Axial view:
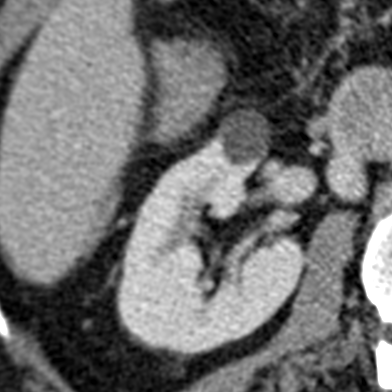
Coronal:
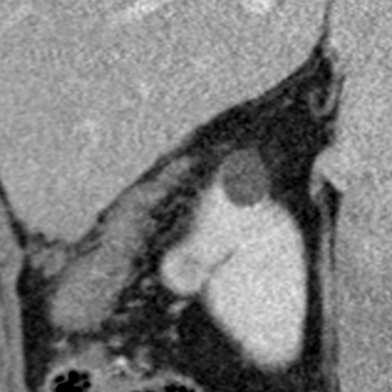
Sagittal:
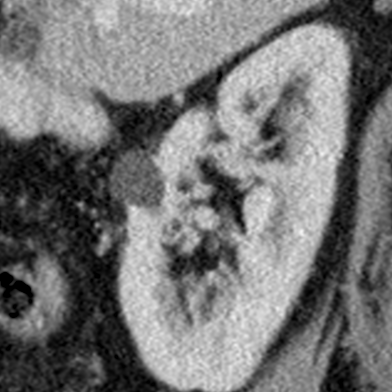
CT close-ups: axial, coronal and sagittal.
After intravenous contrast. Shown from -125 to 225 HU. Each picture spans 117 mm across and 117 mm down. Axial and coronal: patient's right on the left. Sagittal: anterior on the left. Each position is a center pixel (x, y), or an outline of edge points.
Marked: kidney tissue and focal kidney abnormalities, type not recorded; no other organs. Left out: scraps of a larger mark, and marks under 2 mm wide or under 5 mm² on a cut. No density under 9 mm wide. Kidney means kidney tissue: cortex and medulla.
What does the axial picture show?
Right kidney tissue: outline (215, 138) (220, 138) (223, 151) (232, 164) (242, 165) (249, 162) (257, 162) (257, 165) (224, 212) (214, 214) (205, 210) (197, 215) (193, 235) (194, 243) (201, 252) (201, 263) (193, 282) (195, 287) (203, 296) (217, 294) (236, 279) (241, 262) (249, 251) (276, 237) (291, 238) (302, 248) (304, 265) (300, 273) (300, 282) (290, 291) (281, 306) (259, 328) (243, 338) (221, 343) (198, 353) (156, 348) (142, 342) (122, 326) (119, 291) (127, 248) (139, 214) (159, 179) (166, 172) (182, 163) (201, 145) (210, 143), cut through its mid portion.
The right kidney has a lesion of 18 x 17 mm, anterior part, outline (244, 109) (254, 109) (262, 114) (269, 131) (270, 149) (268, 154) (261, 160) (244, 165) (233, 165) (224, 155) (223, 146) (219, 138) (219, 125) (225, 117); attenuation near 10 HU, close to water in density.
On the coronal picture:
Right kidney tissue: outline (215, 181) (219, 182) (219, 186) (228, 198) (240, 207) (252, 205) (264, 195) (272, 197) (279, 208) (300, 230) (301, 243) (305, 254) (307, 319) (297, 358) (287, 366) (268, 367) (255, 362) (212, 308) (210, 294) (207, 290) (200, 291) (188, 297) (178, 295) (175, 292) (176, 287) (187, 287) (193, 281) (198, 272) (198, 265) (194, 261) (181, 261) (173, 271) (167, 272) (165, 270) (170, 253) (205, 218) (200, 199).
8 x 8 mm lesion of the right kidney, lateral part, outline (181, 260) (195, 260) (199, 265) (198, 275) (195, 280) (188, 286) (180, 285) (172, 276) (173, 268). Lesion of the right kidney, 18 x 16 mm, outline (242, 150) (254, 150) (257, 153) (270, 172) (270, 189) (269, 193) (258, 203) (251, 206) (238, 207) (232, 204) (224, 195) (219, 183) (221, 181) (220, 170) (225, 160).
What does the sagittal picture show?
Right kidney tissue: outline (308, 24) (322, 24) (336, 28) (348, 50) (345, 140) (338, 166) (335, 200) (326, 225) (289, 314) (250, 373) (243, 387) (230, 391) (202, 391) (170, 388) (158, 378) (143, 360) (119, 305) (119, 262) (127, 239) (125, 205) (130, 203) (156, 212) (162, 205) (164, 194) (164, 180) (159, 170) (144, 157) (144, 151) (150, 148) (160, 148) (191, 111) (210, 107) (215, 102) (224, 77) (228, 72) (257, 50) (273, 43) (285, 31).
The right kidney has a lesion of 20 x 16 mm, anterior mid portion, outline (131, 150) (142, 151) (157, 166) (164, 178) (164, 197) (159, 212) (153, 213) (130, 204) (126, 200) (115, 198) (110, 191) (109, 183) (114, 162) (121, 155).
The lesion at center (244, 137) (axial), center (244, 178) (coronal) and center (137, 181) (sagittal) is one and the same: right kidney, anterior mid portion, transverse 15 mm, AP 17 mm, craniocaudal 19 mm.